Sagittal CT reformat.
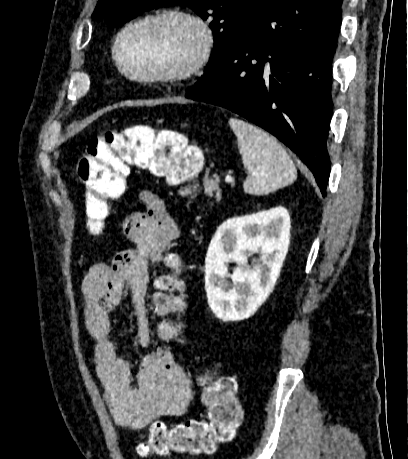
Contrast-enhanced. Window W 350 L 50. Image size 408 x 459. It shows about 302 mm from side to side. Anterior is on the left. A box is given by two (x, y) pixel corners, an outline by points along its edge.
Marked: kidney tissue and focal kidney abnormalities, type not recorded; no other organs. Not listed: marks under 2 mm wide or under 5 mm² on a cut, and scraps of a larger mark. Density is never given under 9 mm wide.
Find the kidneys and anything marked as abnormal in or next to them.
Left kidney tissue: (202, 206)-(293, 324).